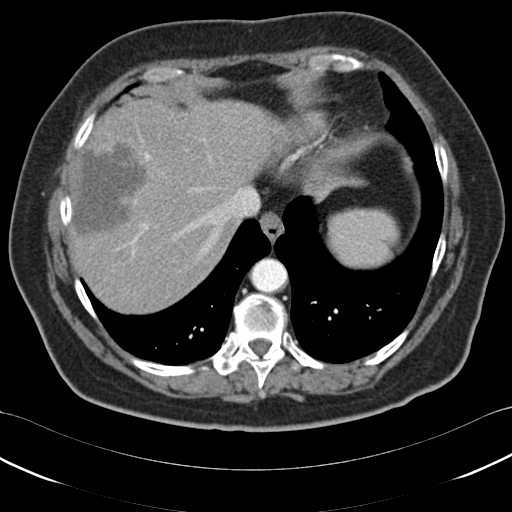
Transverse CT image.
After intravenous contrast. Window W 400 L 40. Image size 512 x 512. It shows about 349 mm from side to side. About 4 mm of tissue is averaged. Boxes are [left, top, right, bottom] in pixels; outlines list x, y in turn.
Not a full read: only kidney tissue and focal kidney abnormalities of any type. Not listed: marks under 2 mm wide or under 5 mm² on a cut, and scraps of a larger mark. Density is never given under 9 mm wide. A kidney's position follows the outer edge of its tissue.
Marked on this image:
The slice lies above the level of the kidneys, by about 3 cm; no kidney tissue is cut.